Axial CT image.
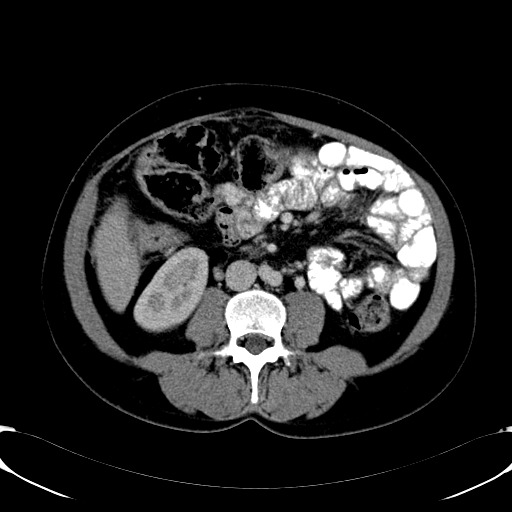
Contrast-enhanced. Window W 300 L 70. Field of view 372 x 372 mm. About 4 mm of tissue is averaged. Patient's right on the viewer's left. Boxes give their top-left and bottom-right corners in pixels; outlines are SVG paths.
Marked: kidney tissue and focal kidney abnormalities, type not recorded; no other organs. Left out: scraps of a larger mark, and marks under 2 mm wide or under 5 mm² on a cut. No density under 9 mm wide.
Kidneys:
The right renal parenchyma is at x1=132 y1=245 x2=210 y2=334, at the level of its lower third. The left kidney is not seen on this cut.
No abnormality is recorded in the right kidney on this cut.